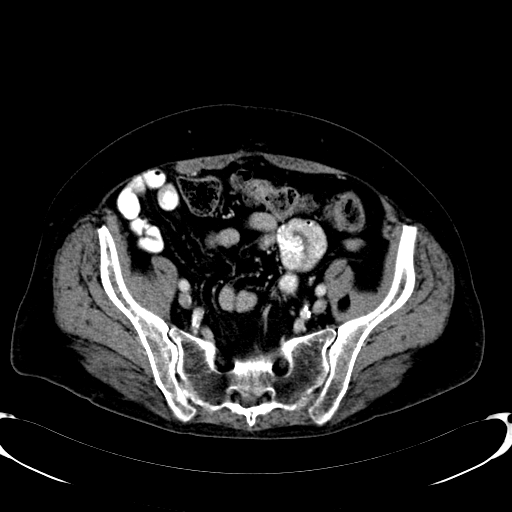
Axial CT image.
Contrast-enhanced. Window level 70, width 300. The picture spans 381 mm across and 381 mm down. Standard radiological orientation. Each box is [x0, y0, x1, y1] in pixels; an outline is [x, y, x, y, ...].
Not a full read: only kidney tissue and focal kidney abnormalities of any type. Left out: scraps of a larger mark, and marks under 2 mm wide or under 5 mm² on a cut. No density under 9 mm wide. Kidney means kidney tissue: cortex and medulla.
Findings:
The slice lies below the level of the kidney, by roughly 6 cm; no kidney tissue is cut.